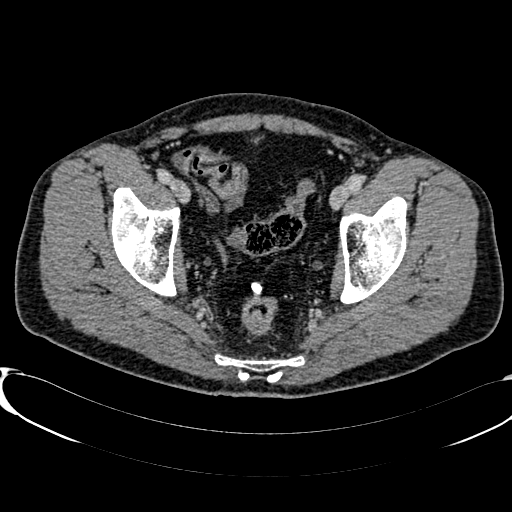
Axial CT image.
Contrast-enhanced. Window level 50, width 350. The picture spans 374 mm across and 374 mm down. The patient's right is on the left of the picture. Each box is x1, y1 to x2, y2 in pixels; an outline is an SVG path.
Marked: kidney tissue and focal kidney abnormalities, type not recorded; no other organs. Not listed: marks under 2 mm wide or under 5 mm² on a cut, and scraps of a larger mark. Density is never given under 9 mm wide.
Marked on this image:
This slice is roughly 16 cm below the level of the kidneys and shows no kidney.